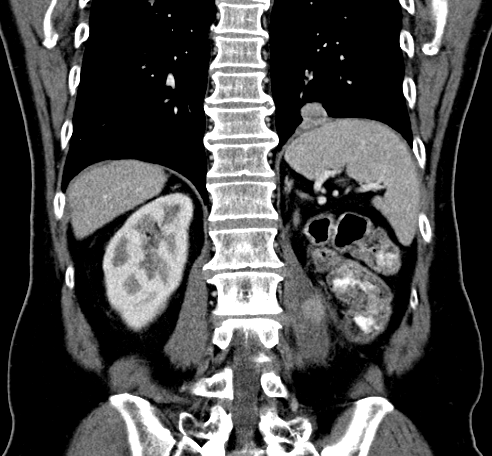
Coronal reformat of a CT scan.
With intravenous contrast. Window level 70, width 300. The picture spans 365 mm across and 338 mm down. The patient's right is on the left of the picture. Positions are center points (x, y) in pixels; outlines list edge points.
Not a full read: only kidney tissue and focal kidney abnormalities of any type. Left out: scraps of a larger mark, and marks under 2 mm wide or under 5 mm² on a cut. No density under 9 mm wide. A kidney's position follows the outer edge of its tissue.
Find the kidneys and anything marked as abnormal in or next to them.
Right kidney tissue: outline (176, 193) (184, 194) (190, 198) (193, 203) (192, 217) (187, 230) (187, 259) (183, 267) (182, 275) (177, 287) (163, 305) (160, 312) (147, 324) (141, 327) (136, 327) (128, 323) (121, 312) (111, 303) (108, 297) (108, 289) (103, 269) (103, 259) (111, 240) (136, 211) (158, 198). The left renal fossa holds no kidney.
The right kidney shows no marked focal abnormality here.